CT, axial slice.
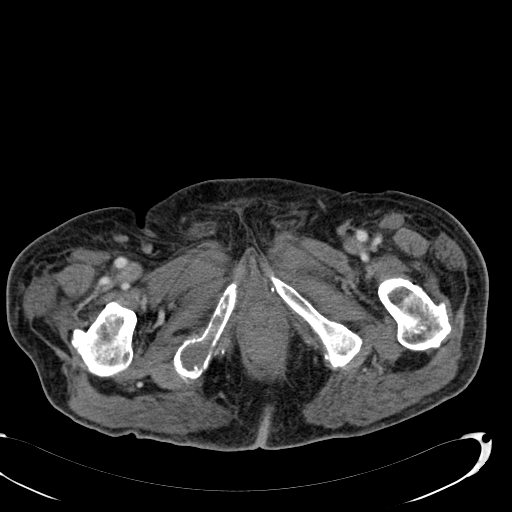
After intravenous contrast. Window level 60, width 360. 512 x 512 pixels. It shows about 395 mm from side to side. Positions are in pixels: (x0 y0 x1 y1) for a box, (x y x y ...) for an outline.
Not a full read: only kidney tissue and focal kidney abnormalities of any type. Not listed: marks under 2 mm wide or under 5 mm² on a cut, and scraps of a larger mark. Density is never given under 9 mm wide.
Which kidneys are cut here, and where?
This slice is roughly 17 cm below the level of the kidneys and shows no kidney.
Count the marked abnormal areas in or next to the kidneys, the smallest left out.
None.